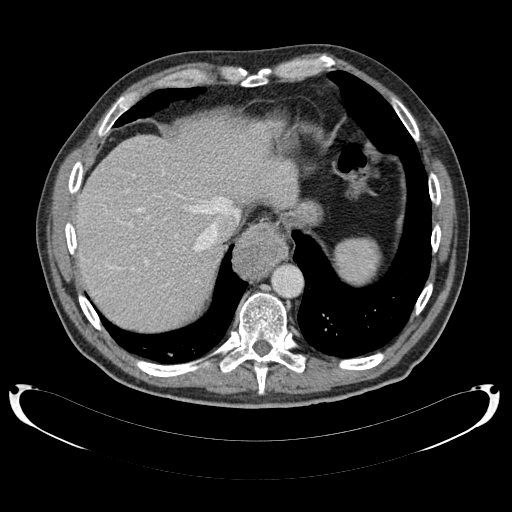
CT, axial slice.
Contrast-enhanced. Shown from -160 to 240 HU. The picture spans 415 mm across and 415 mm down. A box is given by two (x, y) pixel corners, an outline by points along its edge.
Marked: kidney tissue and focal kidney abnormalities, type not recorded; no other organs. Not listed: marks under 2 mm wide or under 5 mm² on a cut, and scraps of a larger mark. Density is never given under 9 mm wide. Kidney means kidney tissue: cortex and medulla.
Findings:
No kidney is on this slice, which lies about 6 cm above the level of the kidneys.